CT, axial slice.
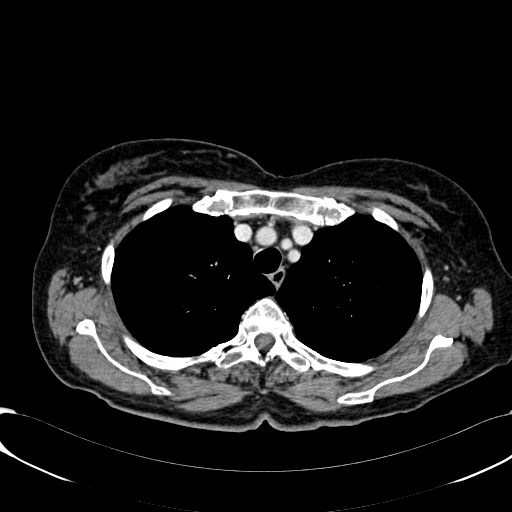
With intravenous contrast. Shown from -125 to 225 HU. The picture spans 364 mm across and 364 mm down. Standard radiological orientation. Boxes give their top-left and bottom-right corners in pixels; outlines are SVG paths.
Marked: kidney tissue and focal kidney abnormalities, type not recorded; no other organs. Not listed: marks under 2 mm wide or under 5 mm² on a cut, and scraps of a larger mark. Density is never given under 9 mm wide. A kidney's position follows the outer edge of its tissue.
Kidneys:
This slice is roughly 23 cm above the level of the kidneys and shows no kidney.